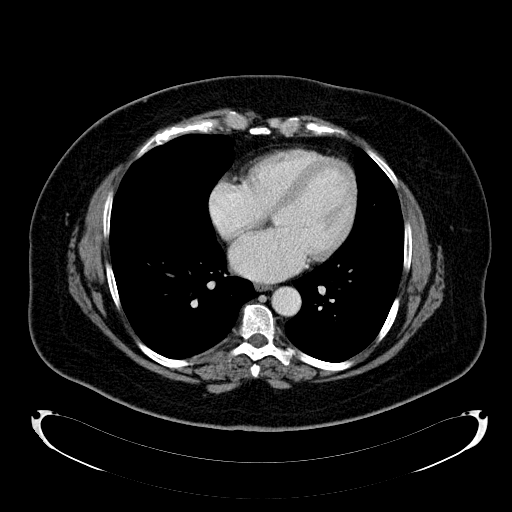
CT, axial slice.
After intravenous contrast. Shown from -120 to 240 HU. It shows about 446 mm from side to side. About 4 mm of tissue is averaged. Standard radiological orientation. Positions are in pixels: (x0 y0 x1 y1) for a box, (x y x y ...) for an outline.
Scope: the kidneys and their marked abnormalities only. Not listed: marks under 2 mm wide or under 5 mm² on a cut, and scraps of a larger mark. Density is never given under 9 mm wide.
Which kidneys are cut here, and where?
This slice is about 11 cm above the level of the kidneys and shows no kidney.
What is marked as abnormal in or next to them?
None.